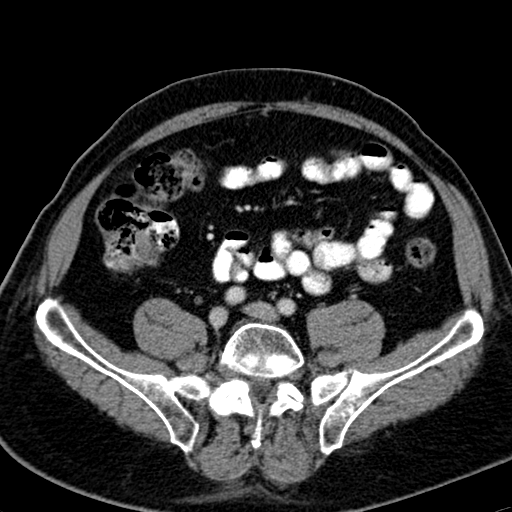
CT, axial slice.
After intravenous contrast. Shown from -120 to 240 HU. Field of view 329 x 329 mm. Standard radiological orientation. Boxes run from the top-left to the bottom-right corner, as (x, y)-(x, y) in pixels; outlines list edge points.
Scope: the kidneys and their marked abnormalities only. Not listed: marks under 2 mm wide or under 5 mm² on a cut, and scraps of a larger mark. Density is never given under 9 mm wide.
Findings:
This slice is roughly 4 cm below the level of the kidneys and shows no kidney.